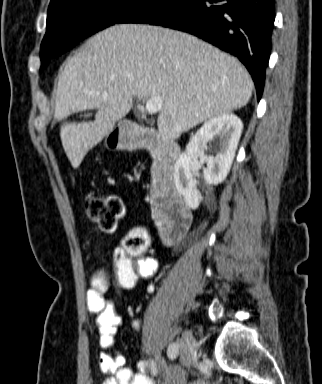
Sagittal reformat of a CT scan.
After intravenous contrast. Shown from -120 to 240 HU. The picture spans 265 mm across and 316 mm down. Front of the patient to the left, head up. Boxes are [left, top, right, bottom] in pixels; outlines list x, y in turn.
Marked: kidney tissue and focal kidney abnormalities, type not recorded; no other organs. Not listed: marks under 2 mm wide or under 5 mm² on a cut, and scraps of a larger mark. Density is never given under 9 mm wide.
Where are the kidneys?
Right kidney tissue: outline [222, 113, 233, 113, 241, 121, 241, 135, 237, 143, 238, 147, 234, 153, 234, 160, 225, 180, 216, 186, 210, 186, 204, 183, 203, 173, 206, 166, 206, 163, 194, 163, 196, 164, 194, 167, 198, 170, 195, 176, 195, 179, 197, 181, 199, 204, 198, 207, 194, 209, 187, 209, 184, 203, 184, 199, 178, 192, 176, 187, 174, 177, 176, 162, 180, 157, 181, 153, 186, 148, 188, 142, 191, 140, 193, 135, 206, 122, 219, 116].
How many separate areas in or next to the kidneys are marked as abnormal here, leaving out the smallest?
None.
No abnormality is recorded in the right kidney on this cut.